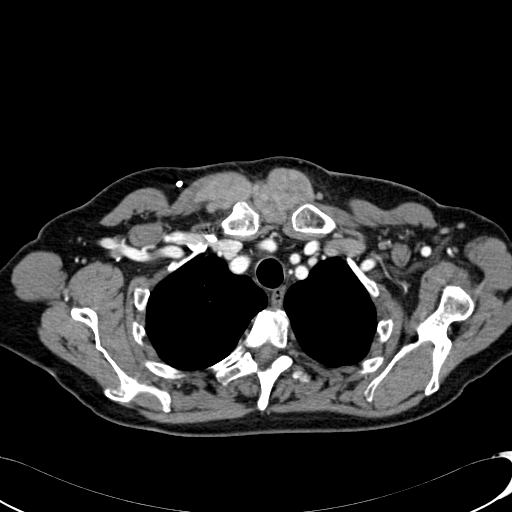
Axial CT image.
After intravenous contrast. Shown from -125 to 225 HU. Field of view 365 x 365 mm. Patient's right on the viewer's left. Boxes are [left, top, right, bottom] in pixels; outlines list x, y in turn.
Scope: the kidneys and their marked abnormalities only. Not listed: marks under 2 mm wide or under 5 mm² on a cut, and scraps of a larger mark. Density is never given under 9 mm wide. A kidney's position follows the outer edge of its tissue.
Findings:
The slice lies above the level of the kidneys, by about 21 cm; no kidney tissue is cut.